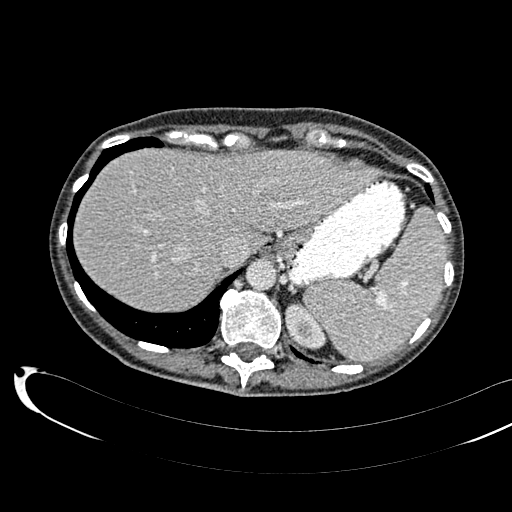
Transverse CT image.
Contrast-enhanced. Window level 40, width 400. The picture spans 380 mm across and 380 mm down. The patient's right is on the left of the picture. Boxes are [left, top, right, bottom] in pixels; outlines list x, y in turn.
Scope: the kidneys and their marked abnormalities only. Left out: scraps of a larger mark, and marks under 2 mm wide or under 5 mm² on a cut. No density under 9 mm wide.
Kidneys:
The right kidney is not seen on this cut. Left kidney tissue: outline [291, 305, 302, 306, 321, 327, 323, 333, 325, 334, 326, 341, 321, 348, 305, 348, 304, 346, 299, 345, 297, 342, 295, 342, 292, 338, 291, 334, 288, 332, 286, 325, 286, 310], cut through its upper pole.
No abnormality is recorded in the left kidney on this cut.